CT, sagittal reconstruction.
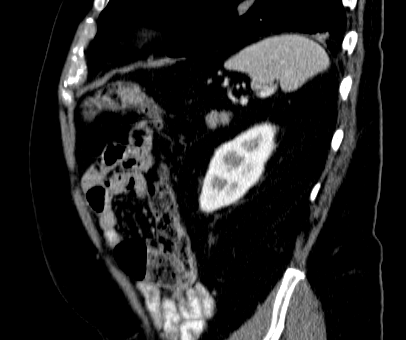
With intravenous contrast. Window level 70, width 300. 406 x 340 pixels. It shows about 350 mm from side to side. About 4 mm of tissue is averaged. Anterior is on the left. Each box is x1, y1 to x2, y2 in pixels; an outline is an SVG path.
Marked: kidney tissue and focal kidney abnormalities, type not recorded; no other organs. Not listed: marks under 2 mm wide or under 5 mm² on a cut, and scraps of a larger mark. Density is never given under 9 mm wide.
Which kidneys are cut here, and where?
Left kidney tissue: x1=198 y1=121 x2=277 y2=215.
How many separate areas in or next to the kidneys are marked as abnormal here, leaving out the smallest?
None.
No lesion is recorded in the left kidney on this cut.